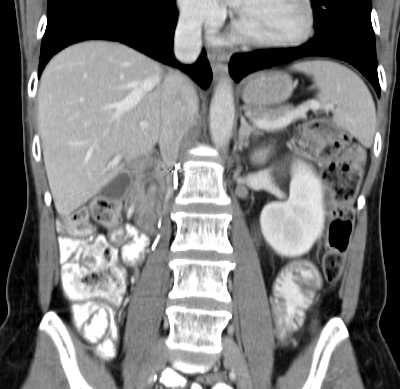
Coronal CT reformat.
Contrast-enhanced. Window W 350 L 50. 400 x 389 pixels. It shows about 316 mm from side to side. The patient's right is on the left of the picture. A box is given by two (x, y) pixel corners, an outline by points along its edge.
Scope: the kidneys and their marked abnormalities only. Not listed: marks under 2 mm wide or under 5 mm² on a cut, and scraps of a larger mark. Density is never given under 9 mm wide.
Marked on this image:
No right kidney on this image. Left kidney (259, 163)-(327, 259).
No focal abnormality is marked in the left kidney on this image.